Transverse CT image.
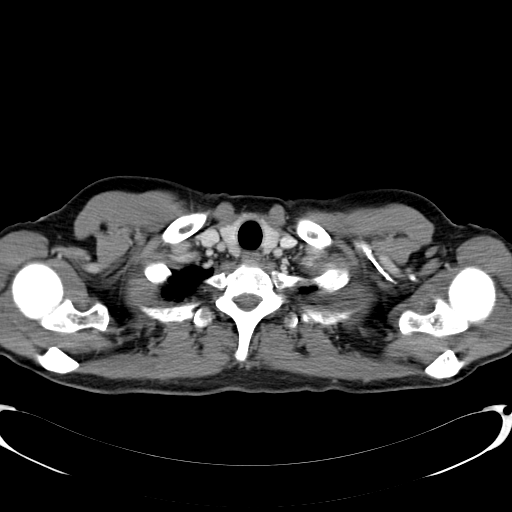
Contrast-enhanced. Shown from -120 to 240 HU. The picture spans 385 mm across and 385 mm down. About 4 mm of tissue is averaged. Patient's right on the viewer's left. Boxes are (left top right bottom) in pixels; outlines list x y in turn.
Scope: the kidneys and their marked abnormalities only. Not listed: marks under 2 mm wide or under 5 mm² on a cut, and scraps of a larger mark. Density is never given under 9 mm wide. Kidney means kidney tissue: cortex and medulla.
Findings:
No kidney is on this slice, which lies about 31 cm above the level of the kidneys.